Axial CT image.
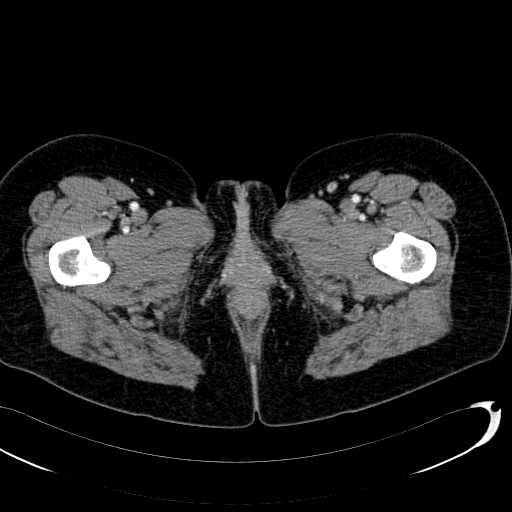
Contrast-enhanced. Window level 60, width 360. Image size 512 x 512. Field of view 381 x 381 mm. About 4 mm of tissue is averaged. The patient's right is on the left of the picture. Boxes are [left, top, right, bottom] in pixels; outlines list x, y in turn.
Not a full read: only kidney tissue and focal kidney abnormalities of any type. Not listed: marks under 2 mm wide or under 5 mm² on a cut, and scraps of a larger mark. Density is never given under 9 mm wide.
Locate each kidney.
No kidney is on this slice, which lies roughly 21 cm below the level of the kidneys.
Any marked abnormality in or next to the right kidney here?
No.
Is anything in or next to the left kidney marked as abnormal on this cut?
No.